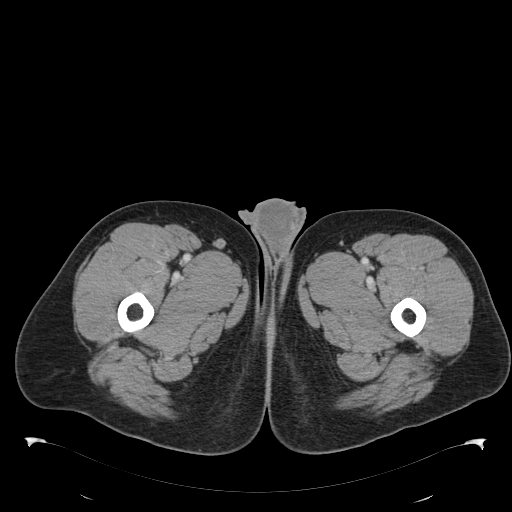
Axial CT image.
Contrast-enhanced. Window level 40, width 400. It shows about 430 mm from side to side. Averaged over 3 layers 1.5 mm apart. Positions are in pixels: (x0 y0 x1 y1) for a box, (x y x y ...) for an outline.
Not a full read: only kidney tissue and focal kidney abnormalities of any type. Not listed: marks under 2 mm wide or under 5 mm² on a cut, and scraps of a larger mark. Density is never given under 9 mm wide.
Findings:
This slice is roughly 32 cm below the level of the kidneys and shows no kidney.